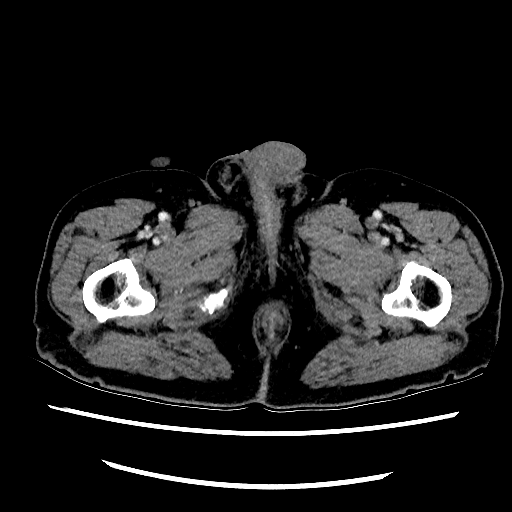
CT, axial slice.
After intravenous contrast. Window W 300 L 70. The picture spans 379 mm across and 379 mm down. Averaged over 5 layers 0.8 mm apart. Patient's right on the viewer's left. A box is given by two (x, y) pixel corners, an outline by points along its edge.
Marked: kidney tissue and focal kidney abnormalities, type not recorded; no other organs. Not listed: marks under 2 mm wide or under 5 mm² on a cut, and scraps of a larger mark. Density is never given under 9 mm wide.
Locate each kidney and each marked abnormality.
The slice lies below the level of the kidneys, by about 25 cm; no kidney tissue is cut.